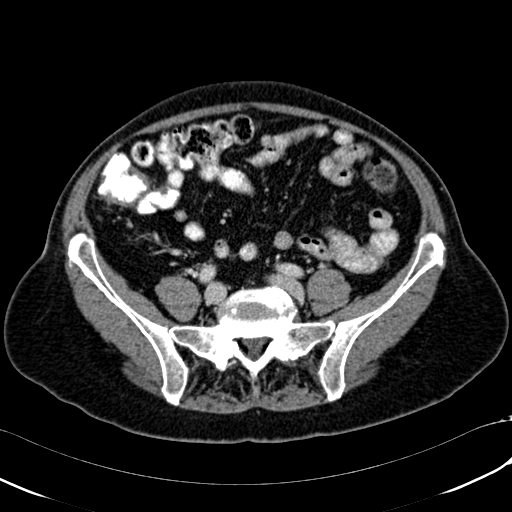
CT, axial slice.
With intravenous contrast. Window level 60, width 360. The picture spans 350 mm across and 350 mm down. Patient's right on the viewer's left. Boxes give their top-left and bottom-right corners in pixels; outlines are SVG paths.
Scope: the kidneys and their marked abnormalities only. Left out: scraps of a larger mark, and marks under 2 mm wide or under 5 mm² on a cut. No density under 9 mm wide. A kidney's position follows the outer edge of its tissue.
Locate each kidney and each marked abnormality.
The slice lies below the level of the kidneys, by about 5 cm; no kidney tissue is cut.